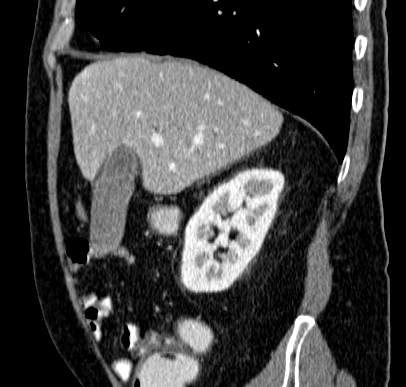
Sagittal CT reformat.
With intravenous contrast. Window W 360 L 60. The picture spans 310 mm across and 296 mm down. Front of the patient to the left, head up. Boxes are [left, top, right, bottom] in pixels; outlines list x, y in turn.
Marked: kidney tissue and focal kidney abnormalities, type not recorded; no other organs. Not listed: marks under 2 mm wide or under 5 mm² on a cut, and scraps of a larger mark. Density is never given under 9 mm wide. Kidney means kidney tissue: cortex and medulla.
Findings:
Right kidney [180, 165, 287, 295].
No focal abnormality is marked in the right kidney on this image.